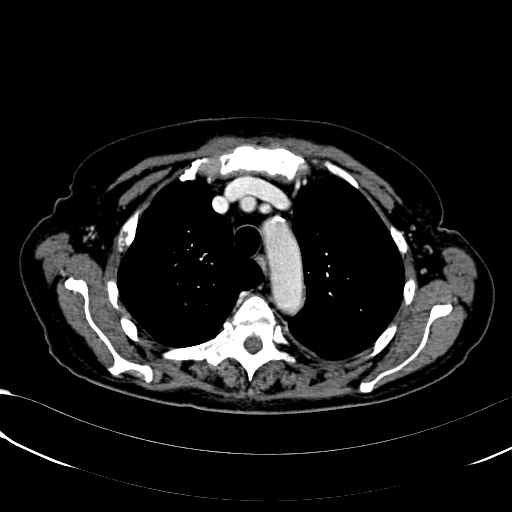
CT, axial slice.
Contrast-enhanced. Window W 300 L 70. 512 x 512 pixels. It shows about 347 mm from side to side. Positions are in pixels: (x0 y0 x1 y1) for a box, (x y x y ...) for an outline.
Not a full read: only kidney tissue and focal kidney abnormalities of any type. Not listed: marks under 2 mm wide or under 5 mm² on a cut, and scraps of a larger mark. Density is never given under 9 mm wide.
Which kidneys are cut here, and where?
The slice lies above the level of the kidneys, by roughly 17 cm; no kidney tissue is cut.
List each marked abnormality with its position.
None.